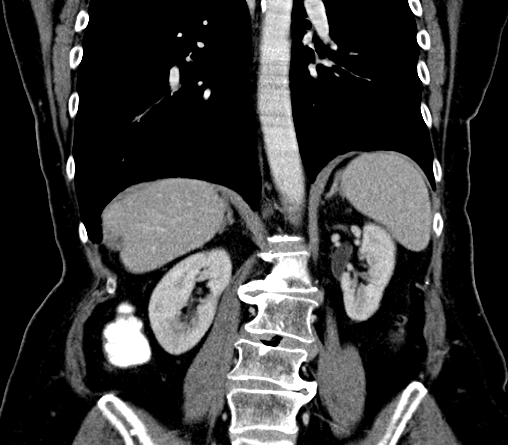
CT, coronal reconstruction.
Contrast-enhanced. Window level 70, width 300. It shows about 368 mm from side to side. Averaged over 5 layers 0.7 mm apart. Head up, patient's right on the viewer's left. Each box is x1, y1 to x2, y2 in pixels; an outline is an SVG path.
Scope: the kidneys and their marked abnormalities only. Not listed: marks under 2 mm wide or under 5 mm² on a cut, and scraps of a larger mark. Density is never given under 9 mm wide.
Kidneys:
Right kidney tissue: outline M220 248L228 254L232 263V271L228 285L218 300V305L216 308L217 313L213 318L209 330L193 349L182 354H171L160 346L152 332L148 316L150 295L157 283L177 263L195 253L215 250Z. Left kidney tissue: outline M368 223L379 225L387 229L390 236L394 239L396 250V265L394 272L389 279L387 287L383 293L380 306L378 309L369 319L365 321H356L351 319L345 311L344 296L341 287V275L344 273L349 274L351 276V279L359 286L366 280L368 276L367 265L364 261L361 260L358 255V251L362 243L363 228Z.
No abnormality is recorded in the left kidney on this cut.